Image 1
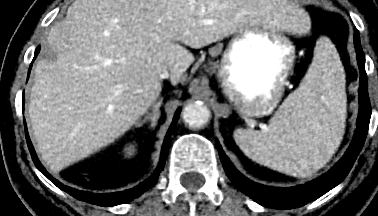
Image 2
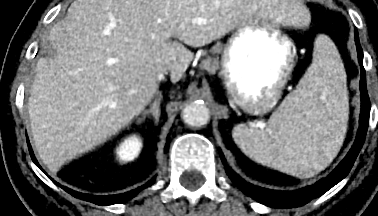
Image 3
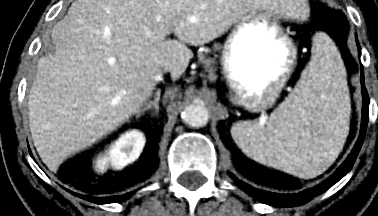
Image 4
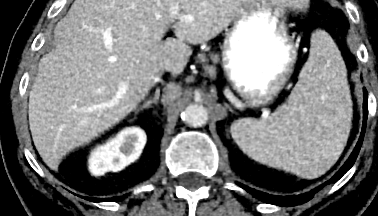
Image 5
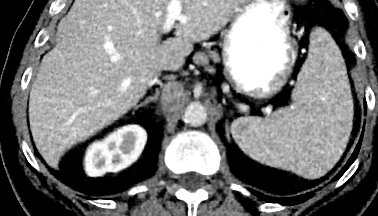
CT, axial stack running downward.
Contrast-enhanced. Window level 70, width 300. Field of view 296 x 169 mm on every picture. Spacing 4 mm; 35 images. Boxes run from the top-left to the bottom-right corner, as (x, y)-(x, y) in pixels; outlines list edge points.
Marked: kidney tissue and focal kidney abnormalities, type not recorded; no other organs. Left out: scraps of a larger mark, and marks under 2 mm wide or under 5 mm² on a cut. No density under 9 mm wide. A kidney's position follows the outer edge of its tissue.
Right kidney: first seen on image 2. Image 5: right kidney (84, 124)-(149, 179). Images 1 to 5: no focal lesion recorded.
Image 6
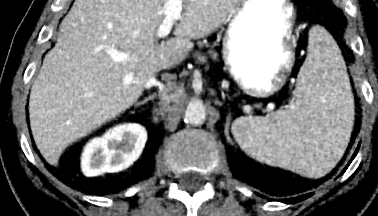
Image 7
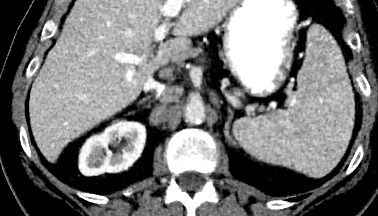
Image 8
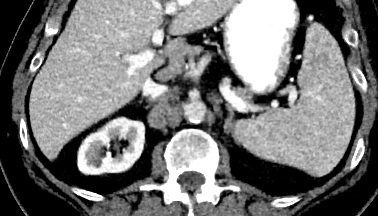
Image 6: right kidney (81, 122)-(149, 179). The right kidney has a focal lesion of 7 by 7 mm, posterolateral part, at the junction of the middle third and upper third, seen on image 8, (92, 158)-(103, 169).
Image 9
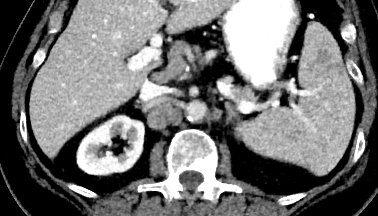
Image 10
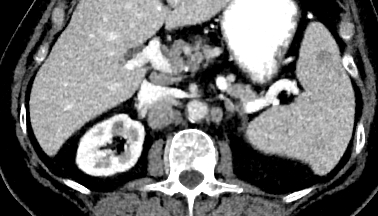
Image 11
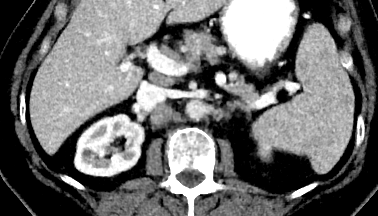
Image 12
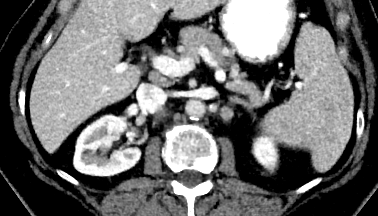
The left kidney comes into view on image 11. On image 10, right kidney (75, 112)-(146, 178). 7 by 6 mm focal lesion of the right kidney, lateral middle third, on images 11 to 12, widest on image 11 at (81, 148)-(92, 158).
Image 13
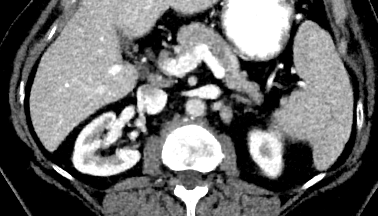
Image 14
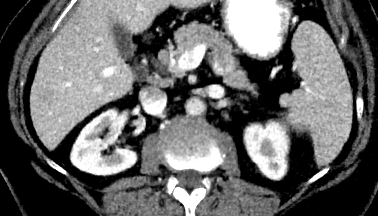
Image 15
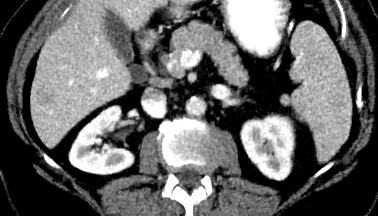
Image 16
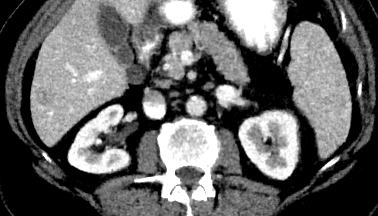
Image 14: right kidney (69, 106)-(138, 177) and left kidney (243, 120)-(291, 182).
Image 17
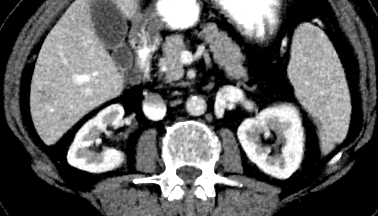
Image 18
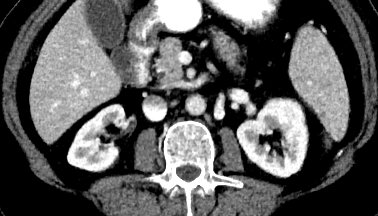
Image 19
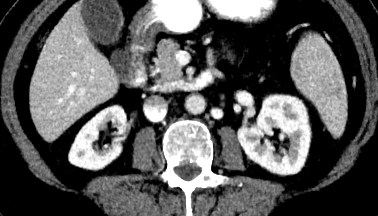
Image 17: right kidney (65, 102)-(127, 175) and left kidney (236, 103)-(306, 181). No focal lesion is marked on images 17 to 19.
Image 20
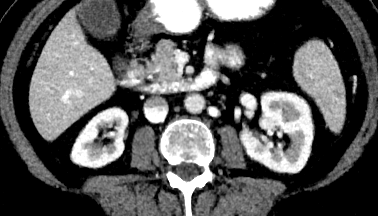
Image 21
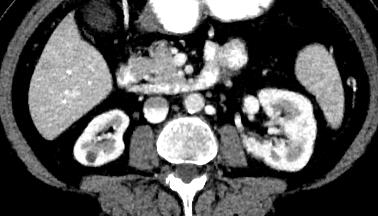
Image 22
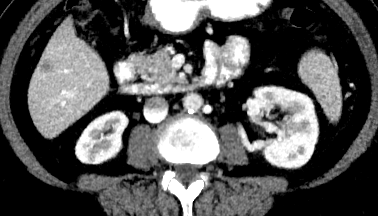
On image 22, right kidney (73, 109)-(130, 166) and left kidney (252, 85)-(321, 170). 10 by 9 mm focal lesion of the right kidney, posterolateral lower third, seen on image 21, (85, 150)-(98, 164); attenuation near 25 HU, hypodense to the adjacent parenchyma (170 HU).
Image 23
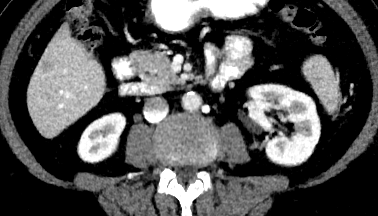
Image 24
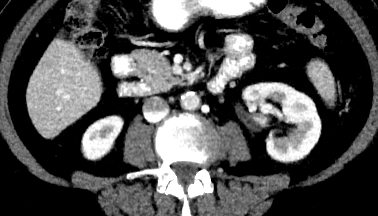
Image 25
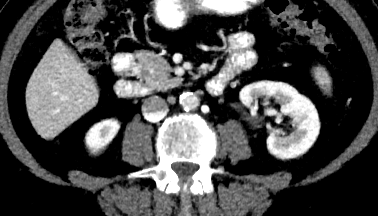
Image 25: right kidney (85, 117)-(123, 154) and left kidney (238, 79)-(322, 159). No focal lesion is marked on images 23 to 25.
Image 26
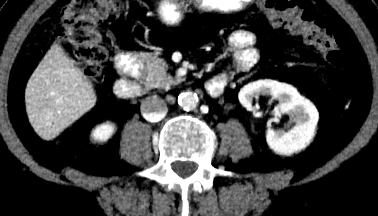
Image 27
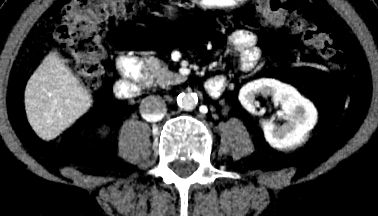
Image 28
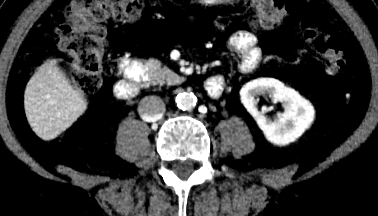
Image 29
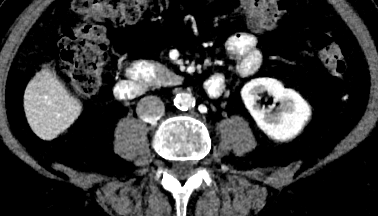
Image 28: left kidney (238, 75)-(317, 146). Images 26 to 29: no focal lesion recorded. Right kidney: last seen on image 26.
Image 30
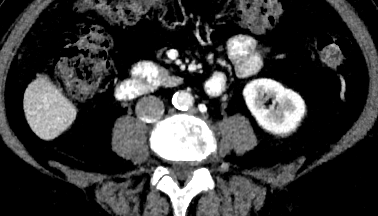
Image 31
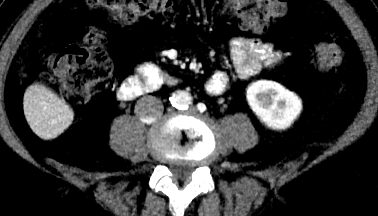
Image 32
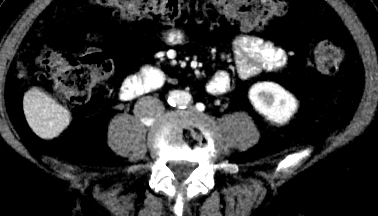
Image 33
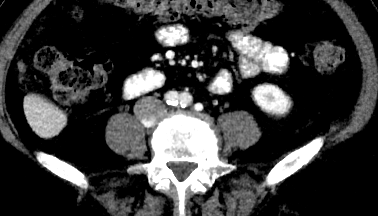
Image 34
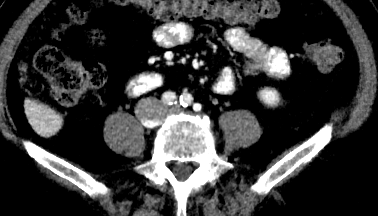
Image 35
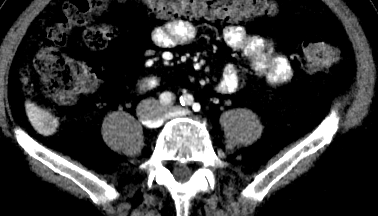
No focal lesion is marked on images 30 to 35. Left kidney: last seen on image 34.
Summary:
Right kidney: about 11 cm long, about 120 mL of kidney tissue, three marked focal lesions.
Left kidney: about 11 cm long, about 140 mL of kidney tissue, no marked focal lesions.